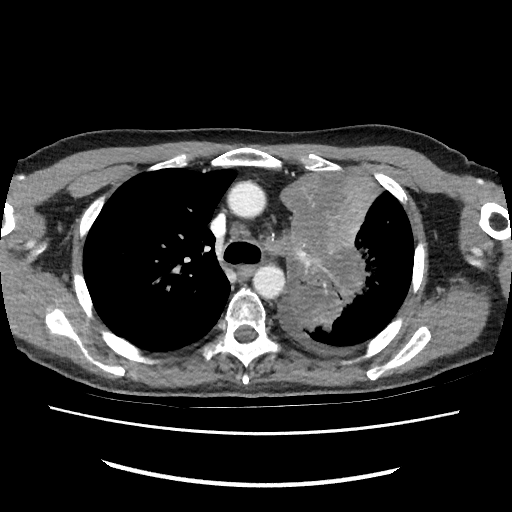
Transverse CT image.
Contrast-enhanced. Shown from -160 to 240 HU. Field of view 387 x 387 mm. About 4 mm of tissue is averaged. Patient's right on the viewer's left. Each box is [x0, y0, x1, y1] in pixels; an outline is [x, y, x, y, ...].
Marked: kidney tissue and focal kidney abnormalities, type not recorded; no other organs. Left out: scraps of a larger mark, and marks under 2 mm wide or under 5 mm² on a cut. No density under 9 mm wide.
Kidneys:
The slice lies above the level of the kidney, by roughly 19 cm; no kidney tissue is cut.